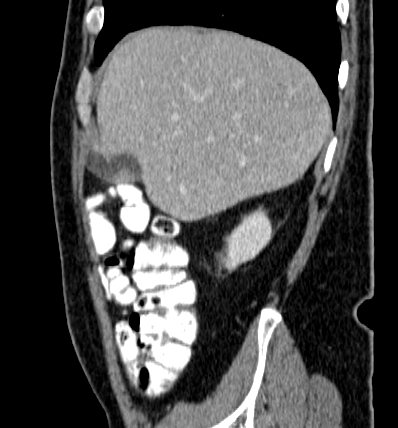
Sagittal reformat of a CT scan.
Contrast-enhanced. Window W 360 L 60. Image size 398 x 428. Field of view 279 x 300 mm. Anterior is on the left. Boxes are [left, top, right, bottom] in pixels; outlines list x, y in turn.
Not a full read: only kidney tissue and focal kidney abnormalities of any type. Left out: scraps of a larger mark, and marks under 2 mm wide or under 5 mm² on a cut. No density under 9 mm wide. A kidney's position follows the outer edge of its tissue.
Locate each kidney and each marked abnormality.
Right kidney tissue: [221, 212, 273, 269].
No focal abnormality is marked in the right kidney on this image.